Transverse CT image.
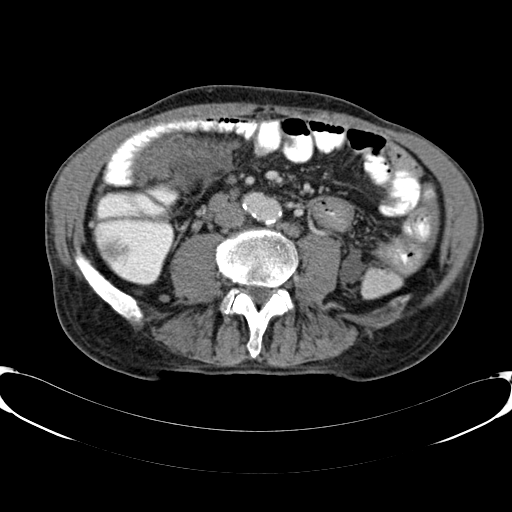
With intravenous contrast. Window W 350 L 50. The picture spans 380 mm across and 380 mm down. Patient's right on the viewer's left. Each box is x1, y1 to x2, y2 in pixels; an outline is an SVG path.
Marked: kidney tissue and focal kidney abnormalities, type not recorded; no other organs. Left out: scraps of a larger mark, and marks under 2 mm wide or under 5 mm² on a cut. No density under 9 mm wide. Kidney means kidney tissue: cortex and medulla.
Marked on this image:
The slice lies below the level of the kidneys, by roughly 4 cm; no kidney tissue is cut.